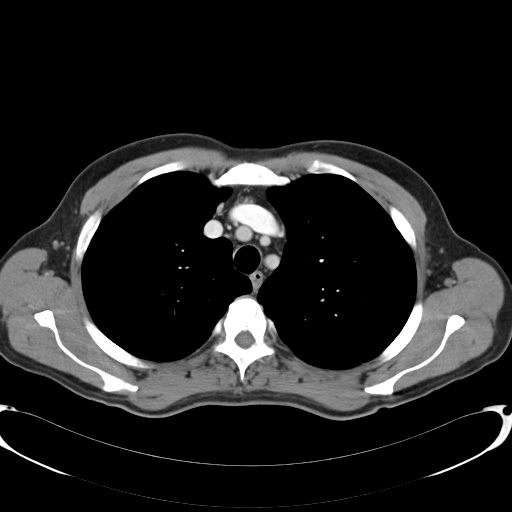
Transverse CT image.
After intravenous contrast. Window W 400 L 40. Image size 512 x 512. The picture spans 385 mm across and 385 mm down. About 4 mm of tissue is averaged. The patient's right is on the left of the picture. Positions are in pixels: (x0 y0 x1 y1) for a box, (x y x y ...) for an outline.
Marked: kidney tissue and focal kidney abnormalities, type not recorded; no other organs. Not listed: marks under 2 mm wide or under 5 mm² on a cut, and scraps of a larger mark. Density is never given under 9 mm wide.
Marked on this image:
The slice lies above the level of the kidneys, by about 25 cm; no kidney tissue is cut.